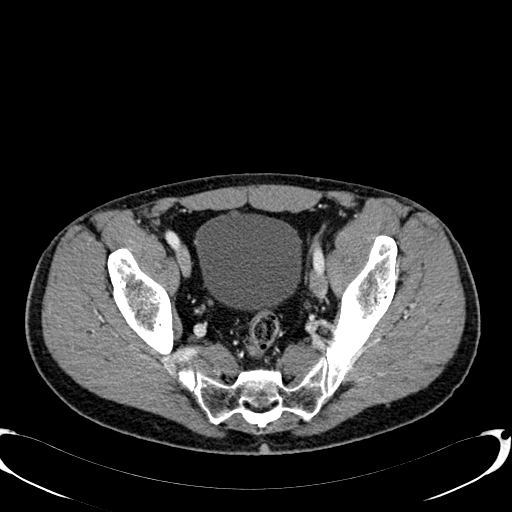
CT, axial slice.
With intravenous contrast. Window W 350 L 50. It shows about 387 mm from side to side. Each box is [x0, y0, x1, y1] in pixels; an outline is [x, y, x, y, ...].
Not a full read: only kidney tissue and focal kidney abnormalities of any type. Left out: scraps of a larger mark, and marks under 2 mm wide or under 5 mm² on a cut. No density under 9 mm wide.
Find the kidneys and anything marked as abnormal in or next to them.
The slice lies below the level of the kidney, by roughly 17 cm; no kidney tissue is cut.